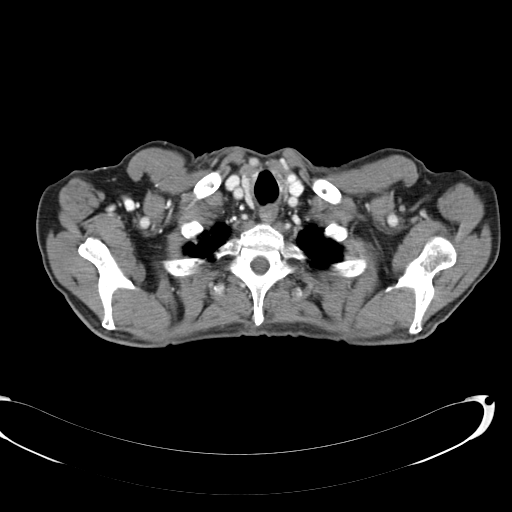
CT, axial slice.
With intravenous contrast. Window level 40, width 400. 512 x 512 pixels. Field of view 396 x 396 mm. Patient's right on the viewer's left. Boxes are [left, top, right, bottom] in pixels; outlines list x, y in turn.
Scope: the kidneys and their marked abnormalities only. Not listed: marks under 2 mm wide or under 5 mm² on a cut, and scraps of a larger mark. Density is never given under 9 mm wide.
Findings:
This slice is roughly 26 cm above the level of the kidney and shows no kidney.